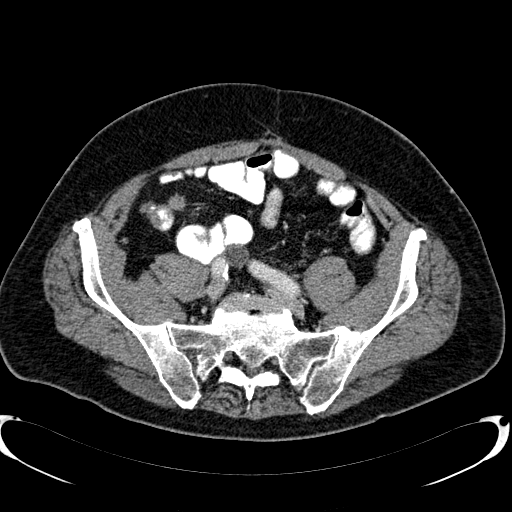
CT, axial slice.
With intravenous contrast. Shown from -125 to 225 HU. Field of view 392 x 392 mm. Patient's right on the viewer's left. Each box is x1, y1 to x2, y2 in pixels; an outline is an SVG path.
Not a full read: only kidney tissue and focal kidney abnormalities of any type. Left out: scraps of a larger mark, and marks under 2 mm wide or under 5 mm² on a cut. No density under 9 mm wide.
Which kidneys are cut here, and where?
No kidney is on this slice, which lies about 6 cm below the level of the kidneys.
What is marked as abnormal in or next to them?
None.